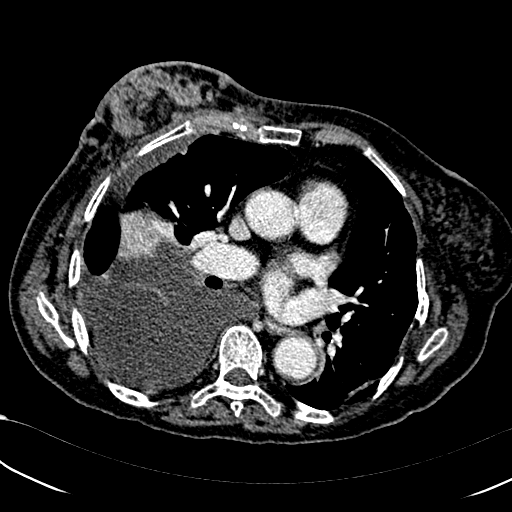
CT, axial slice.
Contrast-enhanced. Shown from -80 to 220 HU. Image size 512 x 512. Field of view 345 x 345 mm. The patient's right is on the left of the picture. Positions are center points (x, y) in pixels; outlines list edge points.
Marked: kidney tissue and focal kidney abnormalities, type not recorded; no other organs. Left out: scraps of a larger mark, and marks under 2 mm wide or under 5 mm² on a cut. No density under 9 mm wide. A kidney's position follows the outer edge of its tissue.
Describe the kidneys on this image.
This slice is about 11 cm above the level of the kidney and shows no kidney.